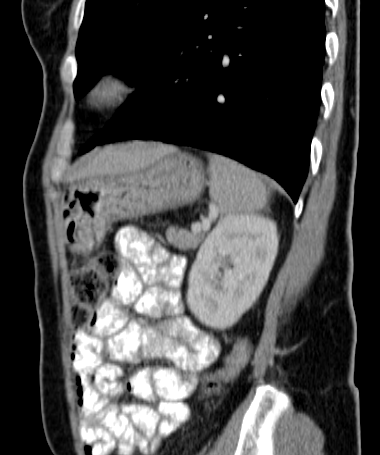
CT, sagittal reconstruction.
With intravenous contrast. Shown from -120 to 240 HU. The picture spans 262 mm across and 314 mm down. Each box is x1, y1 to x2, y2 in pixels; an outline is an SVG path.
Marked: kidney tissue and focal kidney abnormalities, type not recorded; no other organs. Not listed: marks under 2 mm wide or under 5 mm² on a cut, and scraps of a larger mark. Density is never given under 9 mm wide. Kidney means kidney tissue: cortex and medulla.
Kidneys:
Left kidney tissue: outline M233 215H250L271 220L274 223L279 235L278 248L271 270L267 277L268 280L258 298L250 308L233 324L225 329H216L209 326H205L192 312L190 308L188 301V292L190 290V274L192 266L199 253L200 248L207 239L209 233L213 231L223 218Z.
The left kidney shows no marked abnormality here.